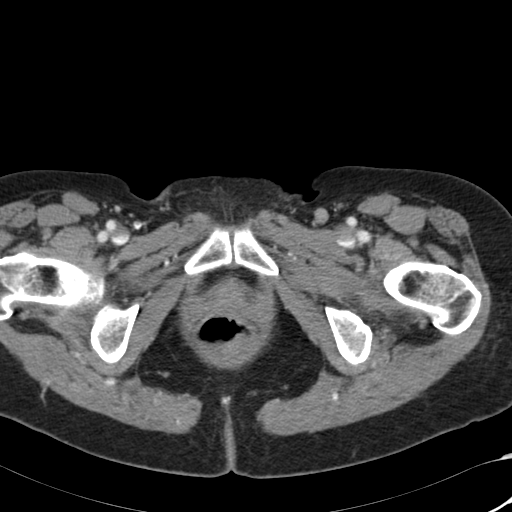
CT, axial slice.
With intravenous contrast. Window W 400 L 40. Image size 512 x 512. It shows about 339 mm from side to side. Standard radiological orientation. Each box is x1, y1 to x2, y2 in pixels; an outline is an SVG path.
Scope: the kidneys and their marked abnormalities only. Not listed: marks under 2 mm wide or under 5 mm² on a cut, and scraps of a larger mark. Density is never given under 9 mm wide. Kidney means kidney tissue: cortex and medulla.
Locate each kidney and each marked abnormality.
No kidney is on this slice, which lies about 20 cm below the level of the kidney.